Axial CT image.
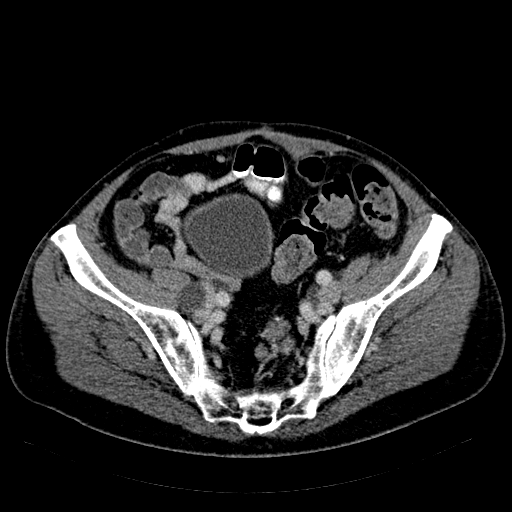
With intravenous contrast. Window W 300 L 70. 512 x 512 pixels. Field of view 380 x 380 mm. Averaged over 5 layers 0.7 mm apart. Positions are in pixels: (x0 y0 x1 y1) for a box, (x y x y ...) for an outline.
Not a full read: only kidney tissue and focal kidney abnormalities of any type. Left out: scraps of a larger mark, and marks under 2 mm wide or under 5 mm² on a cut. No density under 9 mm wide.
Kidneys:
The slice lies below the level of the kidneys, by about 9 cm; no kidney tissue is cut.